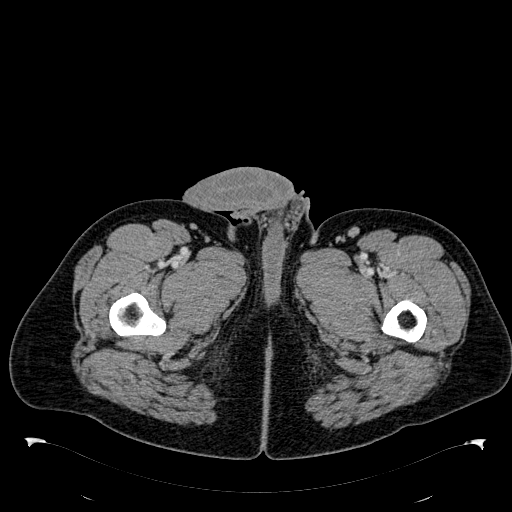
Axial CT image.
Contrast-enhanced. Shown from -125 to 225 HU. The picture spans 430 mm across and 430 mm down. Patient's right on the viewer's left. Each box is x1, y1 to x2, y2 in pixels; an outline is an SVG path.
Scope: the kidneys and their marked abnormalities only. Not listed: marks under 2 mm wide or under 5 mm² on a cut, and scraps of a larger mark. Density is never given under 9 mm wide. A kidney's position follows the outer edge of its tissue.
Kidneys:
The slice lies below the level of the kidneys, by roughly 29 cm; no kidney tissue is cut.